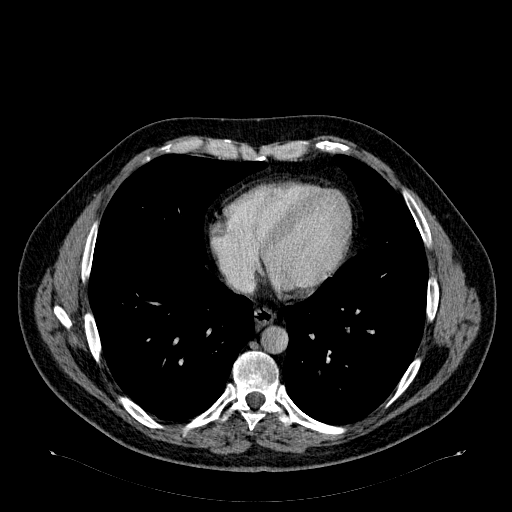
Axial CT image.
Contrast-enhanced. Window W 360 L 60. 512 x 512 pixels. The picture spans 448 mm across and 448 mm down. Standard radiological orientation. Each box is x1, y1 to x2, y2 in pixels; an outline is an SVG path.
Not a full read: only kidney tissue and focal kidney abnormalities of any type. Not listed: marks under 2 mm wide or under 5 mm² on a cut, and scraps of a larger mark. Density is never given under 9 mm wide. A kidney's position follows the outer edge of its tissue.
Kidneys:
The slice lies above the level of the kidneys, by about 10 cm; no kidney tissue is cut.